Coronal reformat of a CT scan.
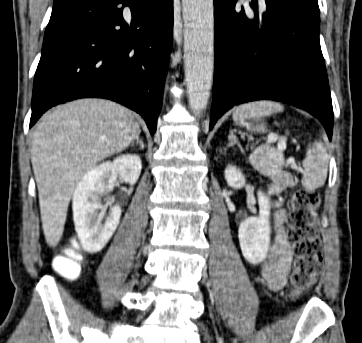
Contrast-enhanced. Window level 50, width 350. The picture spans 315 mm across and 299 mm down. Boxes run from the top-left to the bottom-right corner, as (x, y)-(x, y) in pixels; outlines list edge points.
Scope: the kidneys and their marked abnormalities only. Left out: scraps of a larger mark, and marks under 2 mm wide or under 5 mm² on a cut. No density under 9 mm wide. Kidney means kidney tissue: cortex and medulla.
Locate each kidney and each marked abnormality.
The right renal parenchyma is at (69, 151)-(143, 255). Left kidney tissue: in two parts, outline (229, 165) (234, 165) (239, 169) (239, 171) (243, 174) (243, 178) (247, 179) (246, 184) (244, 184) (239, 188) (233, 188) (227, 184) (227, 178) (226, 177) (227, 174) (224, 169) and outline (261, 191) (268, 193) (272, 205) (272, 220) (270, 222) (271, 235) (269, 237) (270, 249) (267, 252) (267, 255) (257, 265) (254, 265) (246, 260) (243, 256) (238, 231) (244, 219) (251, 215) (260, 214) (258, 208) (258, 193).
No abnormality is recorded in the right kidney on this cut.